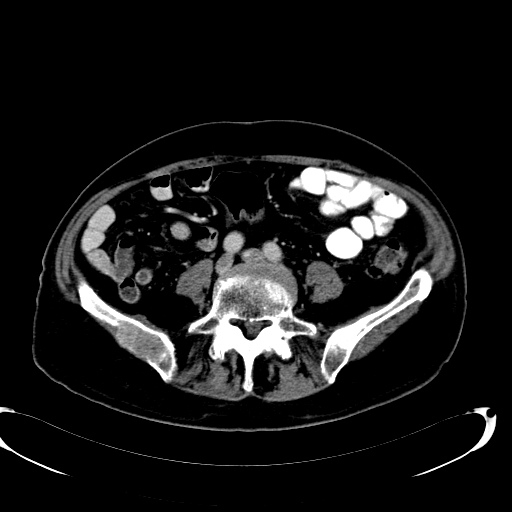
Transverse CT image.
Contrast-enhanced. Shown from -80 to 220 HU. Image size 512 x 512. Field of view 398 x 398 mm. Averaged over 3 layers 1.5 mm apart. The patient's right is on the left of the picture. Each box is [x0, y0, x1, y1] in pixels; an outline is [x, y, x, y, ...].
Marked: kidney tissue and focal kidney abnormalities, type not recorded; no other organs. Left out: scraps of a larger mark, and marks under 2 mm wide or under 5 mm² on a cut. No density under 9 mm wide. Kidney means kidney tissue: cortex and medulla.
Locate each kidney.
No kidney is on this slice, which lies about 6 cm below the level of the kidneys.
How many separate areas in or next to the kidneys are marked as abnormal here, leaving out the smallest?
None.